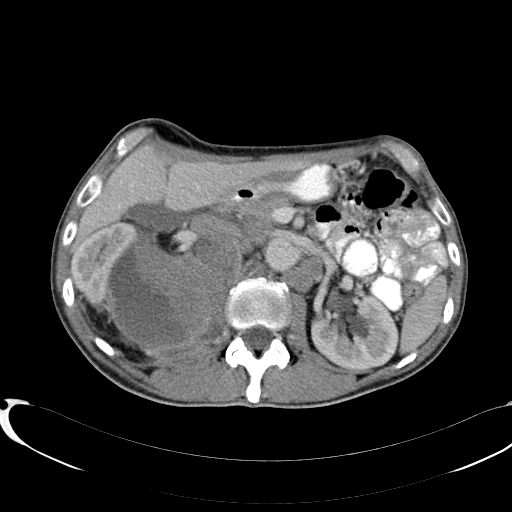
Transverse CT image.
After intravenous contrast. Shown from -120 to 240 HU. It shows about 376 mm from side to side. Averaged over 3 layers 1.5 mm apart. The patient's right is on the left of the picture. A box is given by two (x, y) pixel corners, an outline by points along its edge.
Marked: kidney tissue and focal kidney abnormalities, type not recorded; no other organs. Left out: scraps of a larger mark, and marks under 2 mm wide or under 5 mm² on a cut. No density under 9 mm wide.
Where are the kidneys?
Right kidney tissue: (68, 220)-(140, 305). The left renal parenchyma is at (309, 294)-(401, 373); the slice crosses its mid portion.
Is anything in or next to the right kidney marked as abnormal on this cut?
No. The right kidney shows no marked focal abnormality here.
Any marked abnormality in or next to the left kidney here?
No. No focal abnormality is recorded in the left kidney on this cut.